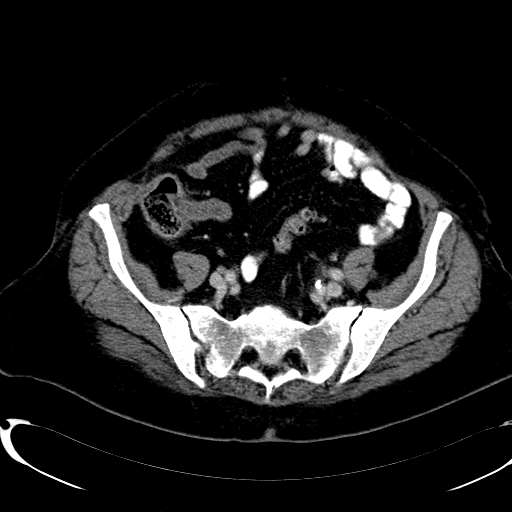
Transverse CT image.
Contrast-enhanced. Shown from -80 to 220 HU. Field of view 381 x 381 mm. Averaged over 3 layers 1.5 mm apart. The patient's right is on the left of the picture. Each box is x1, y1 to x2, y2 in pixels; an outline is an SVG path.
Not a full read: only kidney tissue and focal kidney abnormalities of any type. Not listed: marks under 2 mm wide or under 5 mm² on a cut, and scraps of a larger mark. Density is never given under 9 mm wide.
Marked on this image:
No kidney is on this slice, which lies about 6 cm below the level of the kidneys.